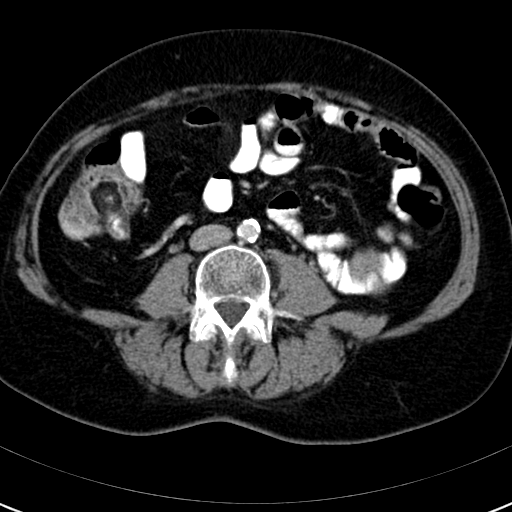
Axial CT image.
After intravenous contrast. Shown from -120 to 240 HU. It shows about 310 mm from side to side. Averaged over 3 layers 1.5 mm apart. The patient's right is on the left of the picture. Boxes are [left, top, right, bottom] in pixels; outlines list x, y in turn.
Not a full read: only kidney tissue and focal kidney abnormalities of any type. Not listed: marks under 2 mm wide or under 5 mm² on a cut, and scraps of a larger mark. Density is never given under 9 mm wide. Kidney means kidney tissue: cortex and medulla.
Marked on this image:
The slice lies below the level of the kidneys, by roughly 3 cm; no kidney tissue is cut.